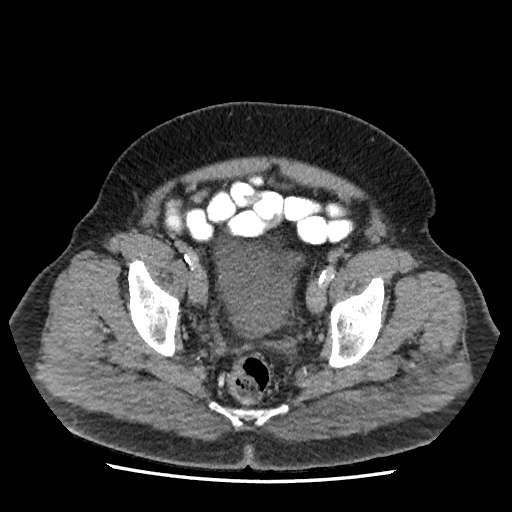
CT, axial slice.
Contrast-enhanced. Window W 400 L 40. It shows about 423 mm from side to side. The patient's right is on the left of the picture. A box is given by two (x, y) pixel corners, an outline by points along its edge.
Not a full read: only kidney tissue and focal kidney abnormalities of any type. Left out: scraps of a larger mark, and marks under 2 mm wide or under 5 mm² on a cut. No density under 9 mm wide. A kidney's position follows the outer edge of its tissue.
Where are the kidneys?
No kidney is on this slice, which lies roughly 11 cm below the level of the kidneys.
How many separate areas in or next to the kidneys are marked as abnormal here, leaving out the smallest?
None.